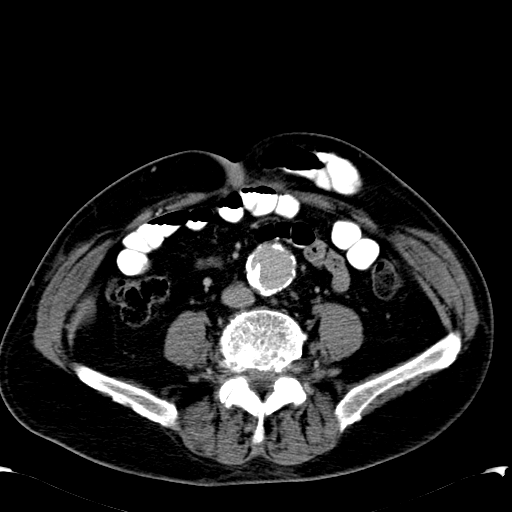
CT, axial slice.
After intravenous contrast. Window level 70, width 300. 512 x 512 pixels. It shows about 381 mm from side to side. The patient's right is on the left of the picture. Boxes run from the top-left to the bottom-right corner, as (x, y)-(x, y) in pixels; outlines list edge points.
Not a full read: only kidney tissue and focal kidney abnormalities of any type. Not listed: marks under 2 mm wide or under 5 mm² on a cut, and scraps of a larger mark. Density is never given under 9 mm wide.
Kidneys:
This slice is roughly 3 cm below the level of the kidneys and shows no kidney.